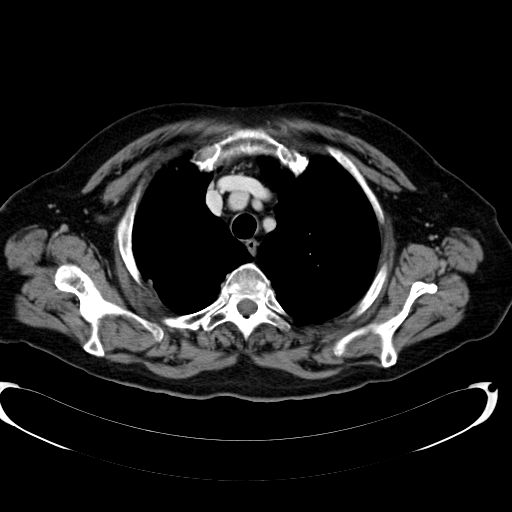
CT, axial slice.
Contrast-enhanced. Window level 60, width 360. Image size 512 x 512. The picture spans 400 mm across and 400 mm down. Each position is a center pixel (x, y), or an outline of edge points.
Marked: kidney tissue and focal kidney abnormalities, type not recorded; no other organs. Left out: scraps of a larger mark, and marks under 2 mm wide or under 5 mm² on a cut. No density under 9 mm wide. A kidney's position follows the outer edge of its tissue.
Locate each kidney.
No kidney is on this slice, which lies roughly 25 cm above the level of the kidneys.
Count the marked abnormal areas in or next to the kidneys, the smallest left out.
None.